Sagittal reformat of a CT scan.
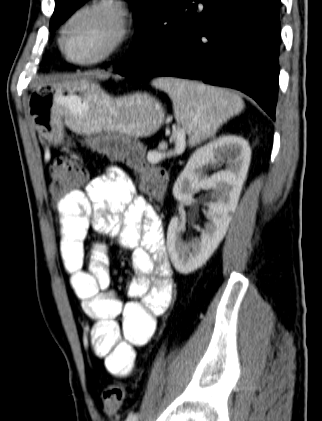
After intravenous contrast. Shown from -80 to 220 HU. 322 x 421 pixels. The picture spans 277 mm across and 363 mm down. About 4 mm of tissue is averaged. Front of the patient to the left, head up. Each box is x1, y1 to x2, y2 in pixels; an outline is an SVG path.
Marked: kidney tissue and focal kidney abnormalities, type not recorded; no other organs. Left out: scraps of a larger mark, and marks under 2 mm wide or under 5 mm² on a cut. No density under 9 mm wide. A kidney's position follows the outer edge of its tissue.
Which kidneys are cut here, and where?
Left kidney tissue: x1=165 y1=132 x2=253 y2=276.
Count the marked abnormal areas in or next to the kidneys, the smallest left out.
One.
The left kidney has a lesion of 5 x 4 mm, posterior middle third, at x1=227 y1=210 x2=235 y2=217.